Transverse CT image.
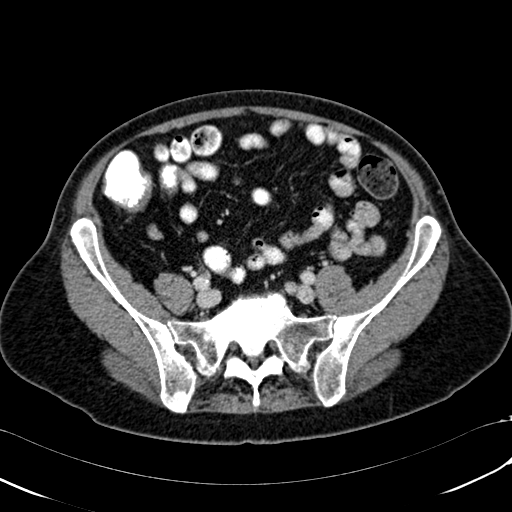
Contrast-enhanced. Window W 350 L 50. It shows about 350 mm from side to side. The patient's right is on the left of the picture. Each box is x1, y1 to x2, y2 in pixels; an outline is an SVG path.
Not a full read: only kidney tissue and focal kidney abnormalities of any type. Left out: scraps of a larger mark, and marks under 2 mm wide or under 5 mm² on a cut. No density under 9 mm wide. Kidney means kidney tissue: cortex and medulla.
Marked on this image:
The slice lies below the level of the kidneys, by roughly 6 cm; no kidney tissue is cut.